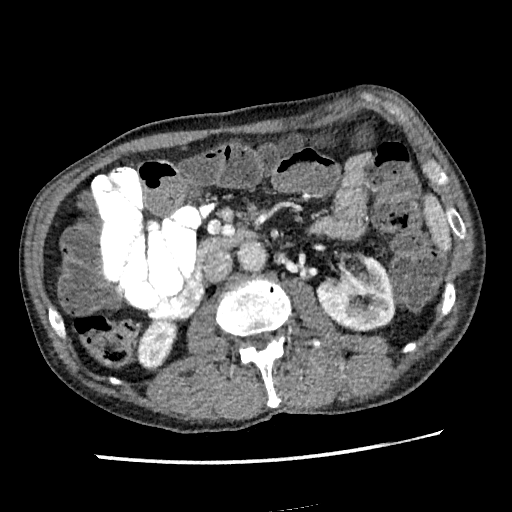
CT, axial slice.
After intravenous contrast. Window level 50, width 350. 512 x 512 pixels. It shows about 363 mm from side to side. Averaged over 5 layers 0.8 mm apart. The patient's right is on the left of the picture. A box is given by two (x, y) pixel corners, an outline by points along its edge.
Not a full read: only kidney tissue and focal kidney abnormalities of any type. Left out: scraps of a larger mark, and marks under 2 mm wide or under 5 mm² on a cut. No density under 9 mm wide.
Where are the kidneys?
Right kidney (136, 318)-(178, 370); the slice crosses its lower pole. Left kidney (315, 256)-(397, 331).
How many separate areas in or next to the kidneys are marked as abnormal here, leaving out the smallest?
None.
No focal abnormality is marked in either kidney on this image.